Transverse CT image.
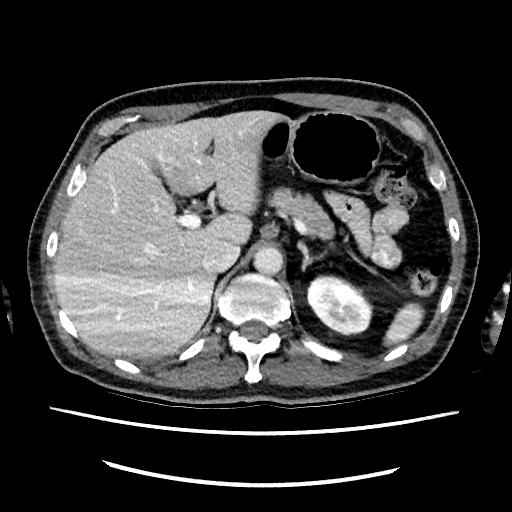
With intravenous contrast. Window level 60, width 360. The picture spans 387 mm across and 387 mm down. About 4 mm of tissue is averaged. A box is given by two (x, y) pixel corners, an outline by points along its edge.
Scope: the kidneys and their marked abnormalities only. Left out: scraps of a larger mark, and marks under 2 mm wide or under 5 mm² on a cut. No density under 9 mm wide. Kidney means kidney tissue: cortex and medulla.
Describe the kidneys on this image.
The right kidney is not seen on this cut. Left kidney (306, 275)-(372, 336), at the level of its upper third.
No abnormality is recorded in the left kidney on this cut.